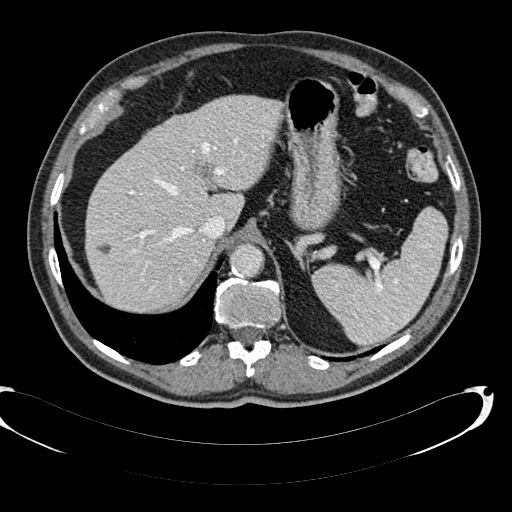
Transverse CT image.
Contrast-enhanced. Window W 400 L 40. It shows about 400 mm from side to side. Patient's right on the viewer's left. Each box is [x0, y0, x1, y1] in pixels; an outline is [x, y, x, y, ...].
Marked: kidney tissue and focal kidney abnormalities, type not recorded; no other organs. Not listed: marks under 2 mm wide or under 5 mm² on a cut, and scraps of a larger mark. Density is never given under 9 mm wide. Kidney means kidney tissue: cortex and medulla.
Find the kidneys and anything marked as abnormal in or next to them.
This slice is roughly 3 cm above the level of the kidney and shows no kidney.